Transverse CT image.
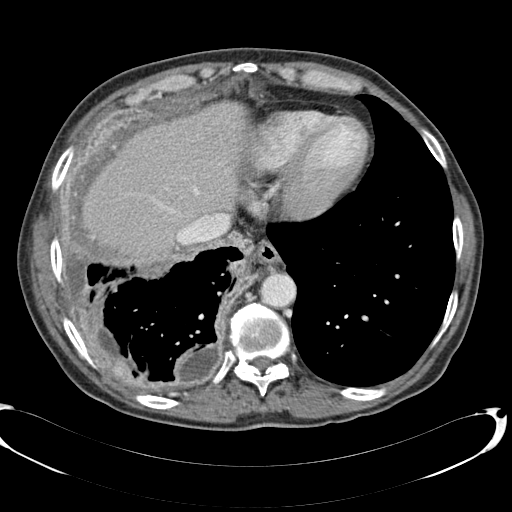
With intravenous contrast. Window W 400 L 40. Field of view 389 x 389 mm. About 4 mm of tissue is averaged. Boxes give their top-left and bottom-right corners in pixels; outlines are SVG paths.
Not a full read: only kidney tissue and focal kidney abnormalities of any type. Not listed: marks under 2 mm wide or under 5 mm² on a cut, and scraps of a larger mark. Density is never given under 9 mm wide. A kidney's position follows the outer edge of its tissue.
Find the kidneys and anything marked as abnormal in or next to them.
The slice lies above the level of the kidney, by about 6 cm; no kidney tissue is cut.